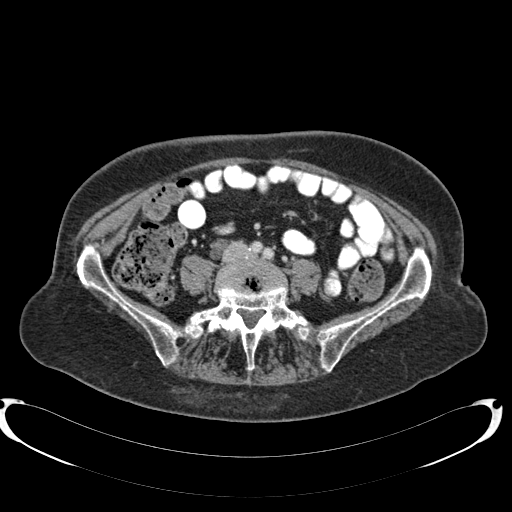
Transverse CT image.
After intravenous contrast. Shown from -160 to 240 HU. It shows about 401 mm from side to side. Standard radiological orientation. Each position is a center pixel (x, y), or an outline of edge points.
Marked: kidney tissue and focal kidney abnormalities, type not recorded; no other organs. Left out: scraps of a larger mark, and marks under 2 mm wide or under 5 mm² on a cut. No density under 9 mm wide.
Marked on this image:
This slice is less than 3 cm below the level of the kidneys and shows no kidney.